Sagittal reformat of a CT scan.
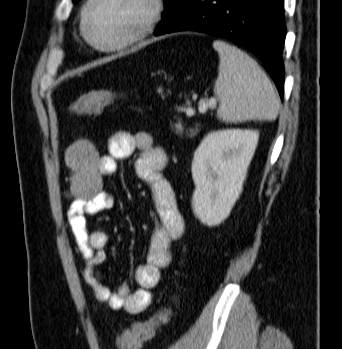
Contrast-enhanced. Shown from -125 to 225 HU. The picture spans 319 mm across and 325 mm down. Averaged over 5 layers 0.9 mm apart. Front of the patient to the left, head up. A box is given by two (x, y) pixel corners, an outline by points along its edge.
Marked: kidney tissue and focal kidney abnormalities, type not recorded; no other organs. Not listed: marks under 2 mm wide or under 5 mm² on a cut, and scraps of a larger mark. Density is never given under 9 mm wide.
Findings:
Left kidney tissue: (190, 128)-(259, 227).
No lesion is recorded in the left kidney on this cut.